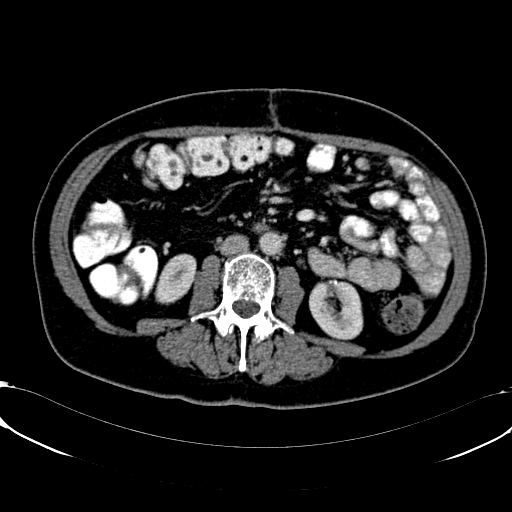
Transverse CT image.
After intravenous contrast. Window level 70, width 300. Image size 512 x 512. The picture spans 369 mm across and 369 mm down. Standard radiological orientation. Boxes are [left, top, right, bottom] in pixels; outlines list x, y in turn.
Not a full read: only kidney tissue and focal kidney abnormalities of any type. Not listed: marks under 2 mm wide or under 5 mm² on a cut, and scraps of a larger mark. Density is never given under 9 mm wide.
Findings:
Right kidney tissue: [153, 252, 199, 306], cut through its lower pole. The left renal parenchyma is at [307, 279, 365, 342]; the slice crosses its lower pole.
9 by 6 mm lesion of the left kidney, anterior part, at [326, 280, 336, 294].